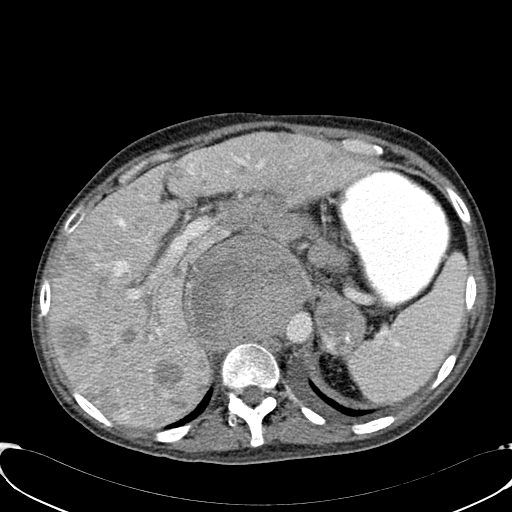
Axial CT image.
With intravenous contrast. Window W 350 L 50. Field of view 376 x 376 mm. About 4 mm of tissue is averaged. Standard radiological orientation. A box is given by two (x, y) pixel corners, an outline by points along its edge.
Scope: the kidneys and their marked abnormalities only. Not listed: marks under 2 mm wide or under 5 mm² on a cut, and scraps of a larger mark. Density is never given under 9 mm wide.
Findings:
The slice lies above the level of the kidneys, by less than 3 cm; no kidney tissue is cut.